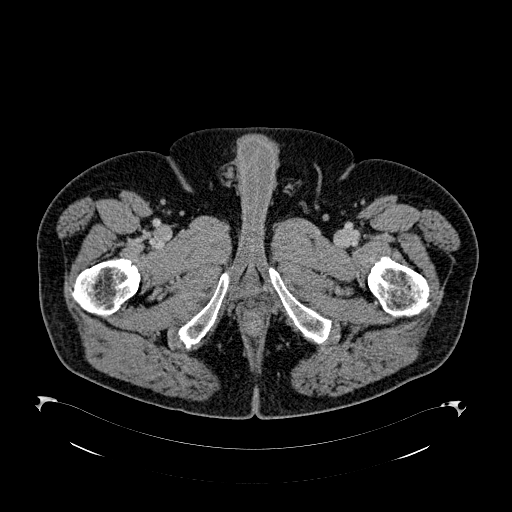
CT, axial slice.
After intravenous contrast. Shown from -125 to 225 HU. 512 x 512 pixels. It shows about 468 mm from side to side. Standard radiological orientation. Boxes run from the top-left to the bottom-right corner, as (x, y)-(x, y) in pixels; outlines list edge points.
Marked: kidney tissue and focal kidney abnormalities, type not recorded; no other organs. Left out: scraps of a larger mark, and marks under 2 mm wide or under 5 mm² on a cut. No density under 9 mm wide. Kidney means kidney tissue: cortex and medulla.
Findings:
No kidney is on this slice, which lies about 27 cm below the level of the kidneys.